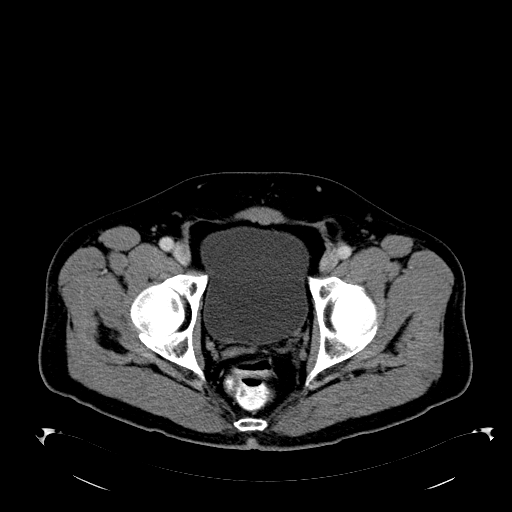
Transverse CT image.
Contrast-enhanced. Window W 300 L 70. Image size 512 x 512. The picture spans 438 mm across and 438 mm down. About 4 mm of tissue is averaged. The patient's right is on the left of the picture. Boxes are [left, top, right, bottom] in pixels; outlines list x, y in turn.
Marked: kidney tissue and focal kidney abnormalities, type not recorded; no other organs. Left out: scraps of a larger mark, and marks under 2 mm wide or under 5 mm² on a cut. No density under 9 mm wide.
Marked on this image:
The slice lies below the level of the kidneys, by about 15 cm; no kidney tissue is cut.